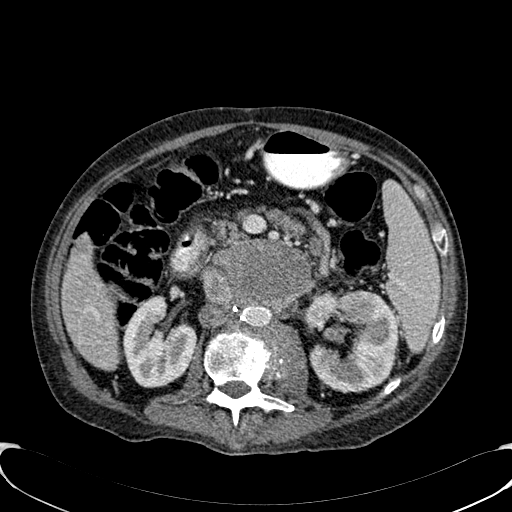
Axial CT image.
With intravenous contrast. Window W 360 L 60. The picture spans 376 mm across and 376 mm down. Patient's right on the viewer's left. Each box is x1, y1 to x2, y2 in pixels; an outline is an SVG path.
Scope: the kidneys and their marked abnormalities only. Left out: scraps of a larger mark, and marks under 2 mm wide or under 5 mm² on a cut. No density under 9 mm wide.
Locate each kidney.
Right kidney tissue: x1=122 y1=295 x2=198 y2=389, cut through its interpolar region. The left renal parenchyma is at x1=306 y1=289 x2=399 y2=392, at the level of its interpolar region.
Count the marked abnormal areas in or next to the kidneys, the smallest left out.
None.
No focal abnormality is marked in either kidney on this image.